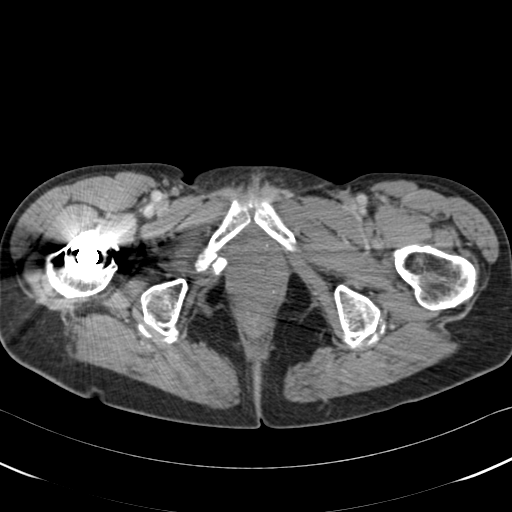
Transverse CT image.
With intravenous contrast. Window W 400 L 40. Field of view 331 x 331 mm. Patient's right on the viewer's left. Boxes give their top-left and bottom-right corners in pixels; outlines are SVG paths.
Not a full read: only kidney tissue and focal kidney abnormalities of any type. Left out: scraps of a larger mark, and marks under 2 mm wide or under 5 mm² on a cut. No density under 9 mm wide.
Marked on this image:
This slice is about 14 cm below the level of the kidneys and shows no kidney.